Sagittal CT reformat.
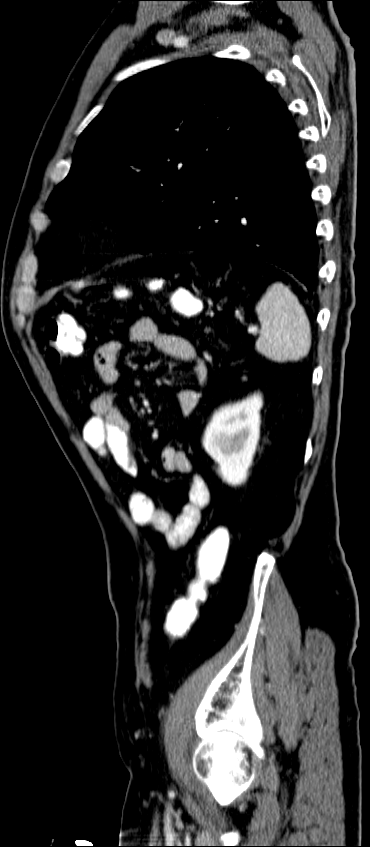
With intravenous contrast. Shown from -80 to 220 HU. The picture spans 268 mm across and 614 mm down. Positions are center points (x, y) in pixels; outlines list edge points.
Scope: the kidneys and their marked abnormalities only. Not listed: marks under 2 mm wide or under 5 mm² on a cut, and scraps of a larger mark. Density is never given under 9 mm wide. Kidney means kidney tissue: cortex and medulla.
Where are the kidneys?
Left kidney tissue: outline (253, 395) (259, 395) (262, 399) (259, 443) (246, 480) (241, 485) (230, 485) (223, 479) (219, 473) (218, 466) (215, 461) (206, 452) (203, 445) (203, 437) (207, 425) (218, 410) (228, 405) (240, 403).
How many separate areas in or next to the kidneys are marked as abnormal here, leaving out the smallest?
None.
No lesion is recorded in the left kidney on this cut.